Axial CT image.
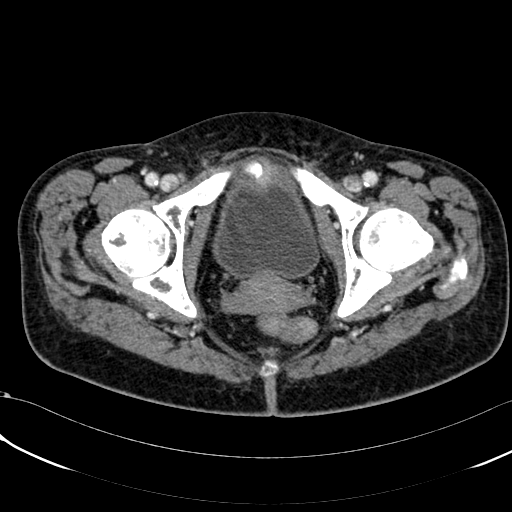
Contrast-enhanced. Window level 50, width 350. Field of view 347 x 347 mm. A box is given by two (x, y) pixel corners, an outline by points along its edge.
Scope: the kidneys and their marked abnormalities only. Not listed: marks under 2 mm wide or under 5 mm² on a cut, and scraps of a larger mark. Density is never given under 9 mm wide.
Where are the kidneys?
The slice lies below the level of the kidneys, by about 15 cm; no kidney tissue is cut.
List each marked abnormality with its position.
None.